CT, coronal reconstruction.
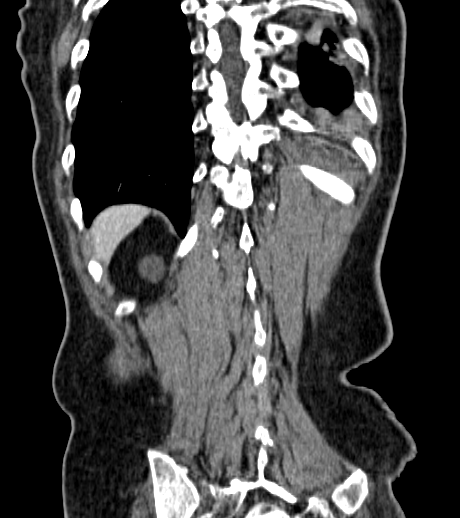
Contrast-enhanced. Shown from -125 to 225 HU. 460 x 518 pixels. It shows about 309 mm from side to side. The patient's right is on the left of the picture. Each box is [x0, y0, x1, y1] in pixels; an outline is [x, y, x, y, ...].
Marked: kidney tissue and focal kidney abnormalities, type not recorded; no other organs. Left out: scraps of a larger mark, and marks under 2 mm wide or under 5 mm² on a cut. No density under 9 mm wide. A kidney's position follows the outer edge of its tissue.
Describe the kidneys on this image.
No right kidney tissue is outlined on this cut, only the focal abnormality. No left kidney on this image.
Focal abnormality of the right kidney, 19 x 18 mm, at [137, 254, 167, 284].